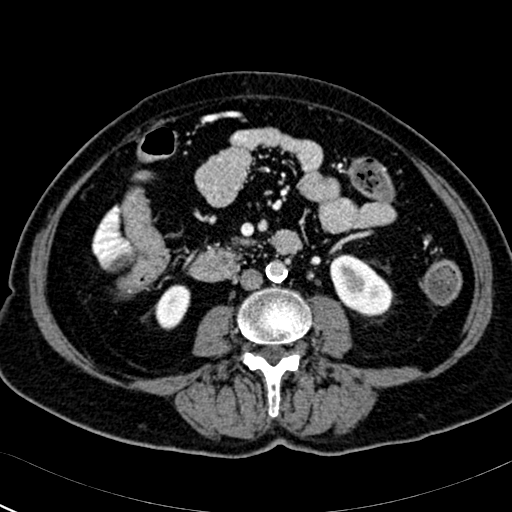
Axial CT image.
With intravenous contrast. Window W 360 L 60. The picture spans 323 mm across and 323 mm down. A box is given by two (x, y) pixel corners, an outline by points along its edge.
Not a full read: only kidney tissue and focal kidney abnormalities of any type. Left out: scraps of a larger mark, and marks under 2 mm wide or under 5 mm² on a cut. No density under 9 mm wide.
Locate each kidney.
Right kidney tissue: (156, 285)-(191, 328), cut through its lower pole. Left kidney (329, 254)-(394, 316); the slice crosses its lower pole.
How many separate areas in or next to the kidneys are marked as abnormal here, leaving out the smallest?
None.
No focal lesion is recorded in either kidney on this cut.